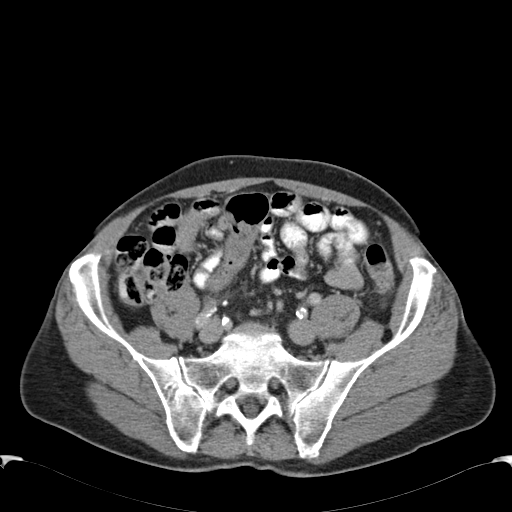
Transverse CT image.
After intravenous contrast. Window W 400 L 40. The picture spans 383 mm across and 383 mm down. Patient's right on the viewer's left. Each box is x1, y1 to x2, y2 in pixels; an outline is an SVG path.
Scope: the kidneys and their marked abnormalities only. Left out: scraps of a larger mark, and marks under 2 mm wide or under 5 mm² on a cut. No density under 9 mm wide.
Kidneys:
This slice is roughly 8 cm below the level of the kidneys and shows no kidney.